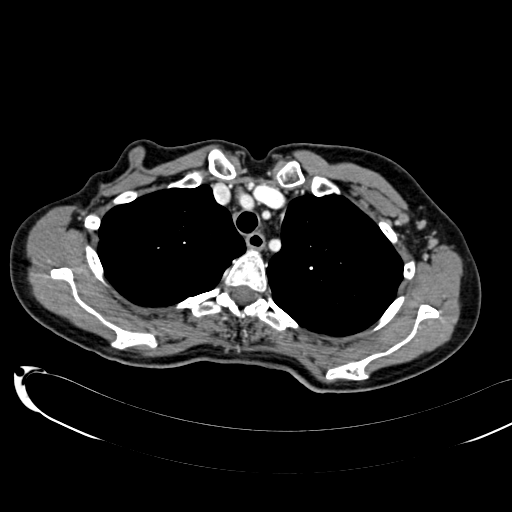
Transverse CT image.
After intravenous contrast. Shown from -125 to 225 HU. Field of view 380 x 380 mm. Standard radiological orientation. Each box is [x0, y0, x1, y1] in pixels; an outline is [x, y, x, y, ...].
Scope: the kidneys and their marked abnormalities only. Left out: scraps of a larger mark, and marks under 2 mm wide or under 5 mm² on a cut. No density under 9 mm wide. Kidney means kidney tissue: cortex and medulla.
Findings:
No kidney is on this slice, which lies about 19 cm above the level of the kidneys.